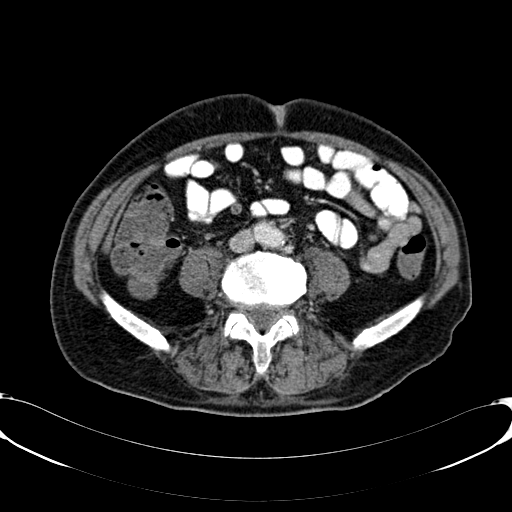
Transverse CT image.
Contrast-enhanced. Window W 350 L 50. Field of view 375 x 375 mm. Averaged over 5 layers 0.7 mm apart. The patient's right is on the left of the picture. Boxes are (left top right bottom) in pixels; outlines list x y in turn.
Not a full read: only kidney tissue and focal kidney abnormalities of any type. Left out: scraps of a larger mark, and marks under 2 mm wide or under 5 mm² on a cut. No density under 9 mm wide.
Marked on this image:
This slice is about 3 cm below the level of the kidneys and shows no kidney.